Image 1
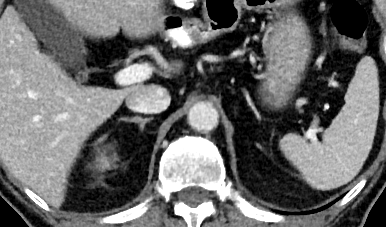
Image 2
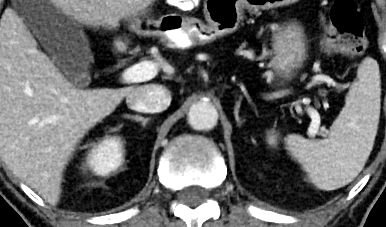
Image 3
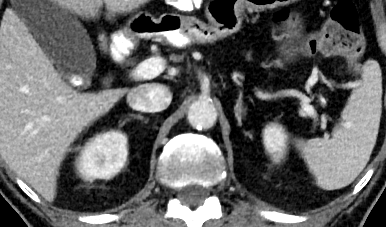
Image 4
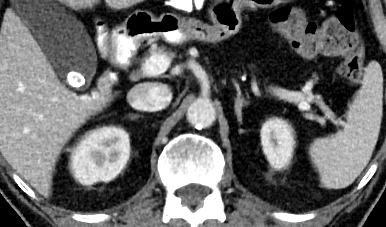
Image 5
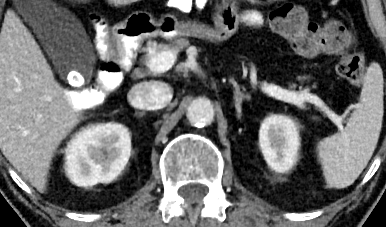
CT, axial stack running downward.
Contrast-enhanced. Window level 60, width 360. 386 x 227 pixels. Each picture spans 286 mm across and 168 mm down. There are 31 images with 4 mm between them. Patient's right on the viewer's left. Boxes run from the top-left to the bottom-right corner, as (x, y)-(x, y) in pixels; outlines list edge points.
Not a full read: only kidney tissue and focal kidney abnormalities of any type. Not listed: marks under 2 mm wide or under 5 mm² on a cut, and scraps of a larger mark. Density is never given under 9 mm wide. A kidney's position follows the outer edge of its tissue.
The right kidney comes into view on image 1. Left kidney: first seen on image 2. Image 2: right kidney (84, 134)-(126, 176) and left kidney (264, 128)-(281, 149). Images 1 to 5: no lesion recorded.
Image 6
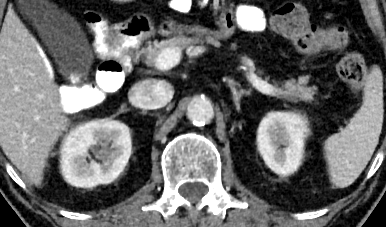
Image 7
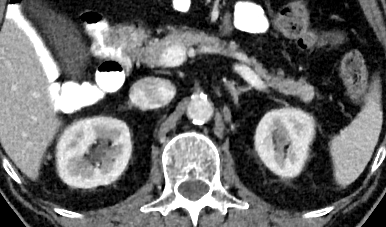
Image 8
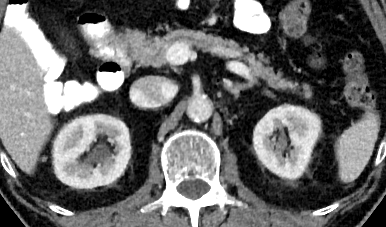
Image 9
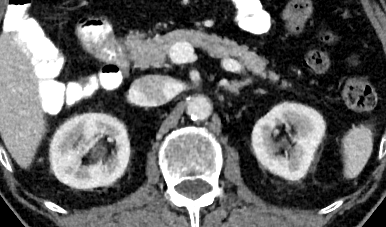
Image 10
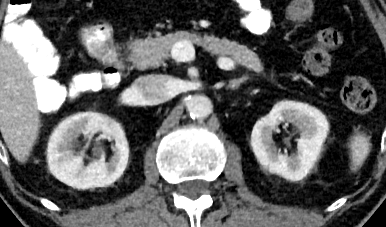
Image 6: right kidney (59, 117)-(134, 190) and left kidney (255, 110)-(313, 179). No lesion is marked on images 6 to 10.
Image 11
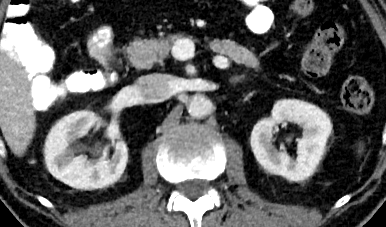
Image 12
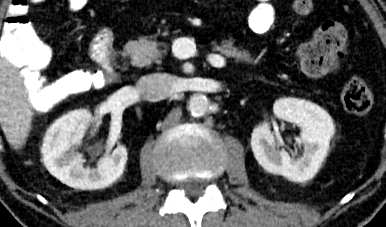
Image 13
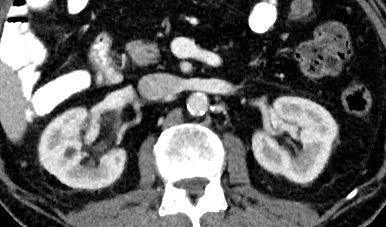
Image 12: right kidney (40, 107)-(129, 192) and left kidney (248, 95)-(337, 184). The right kidney shows a lesion that goes on past image 13.
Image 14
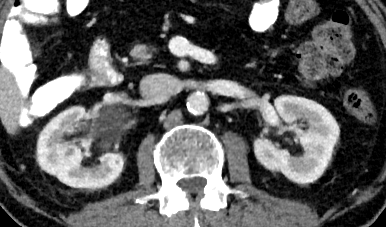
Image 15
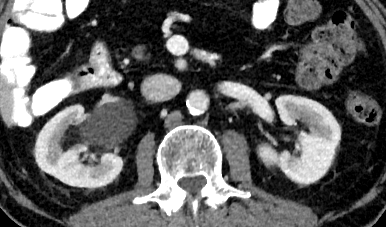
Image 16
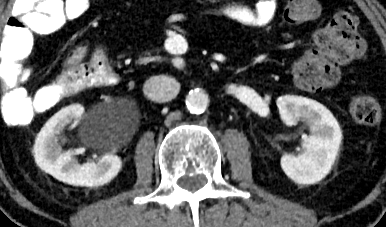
On image 16, right kidney (30, 102)-(123, 190) and left kidney (275, 92)-(344, 187). 11 x 8 mm lesion of the right kidney, mid portion, seen from image 13 to 14; on image 13 it is at (63, 146)-(78, 160).
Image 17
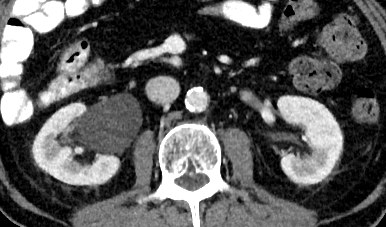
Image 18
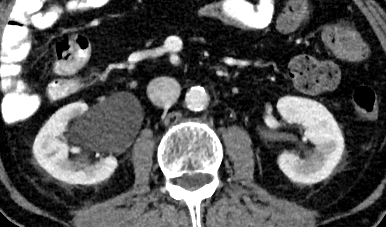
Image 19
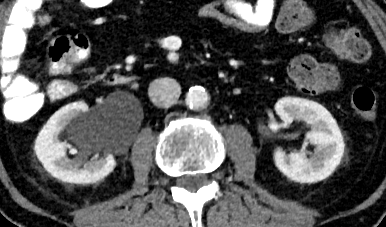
On image 17, right kidney (30, 101)-(121, 187) and left kidney (276, 93)-(345, 187). Images 17 to 19: no lesion recorded.
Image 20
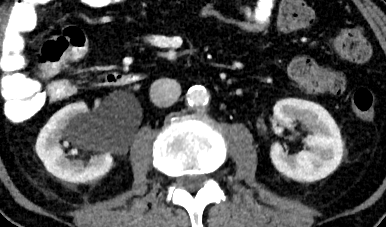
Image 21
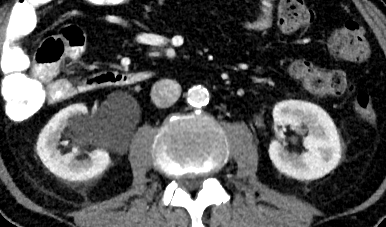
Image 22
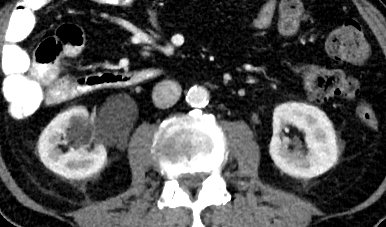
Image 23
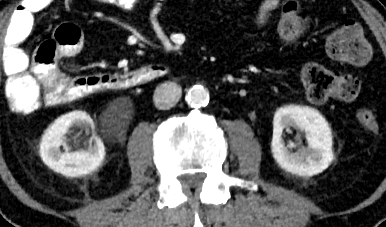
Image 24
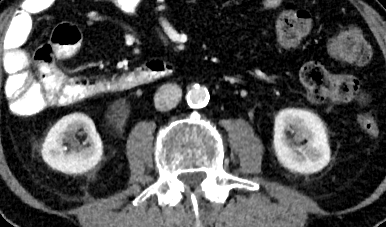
On image 23, right kidney (38, 109)-(106, 179) and left kidney (269, 103)-(336, 179). No lesion is marked on images 20 to 24.
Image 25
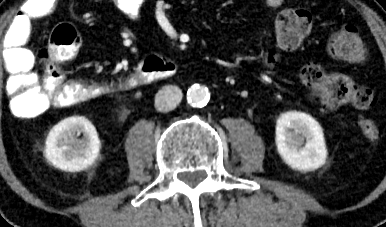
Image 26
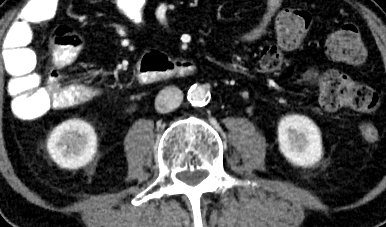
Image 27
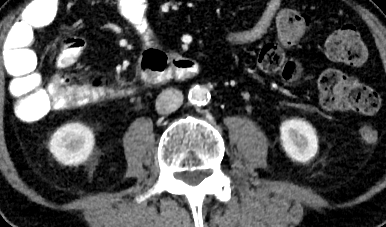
Image 27: right kidney (48, 119)-(96, 167) and left kidney (279, 117)-(319, 164). No lesion is marked on images 25 to 27.
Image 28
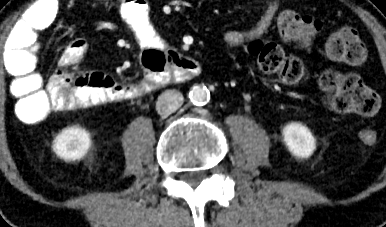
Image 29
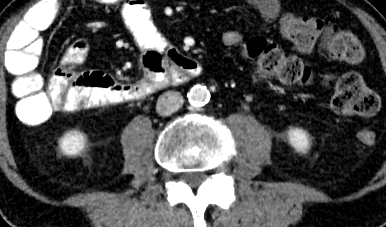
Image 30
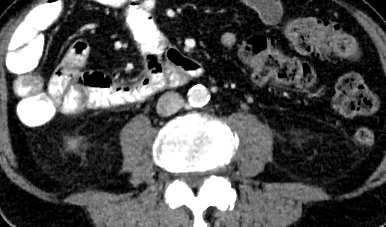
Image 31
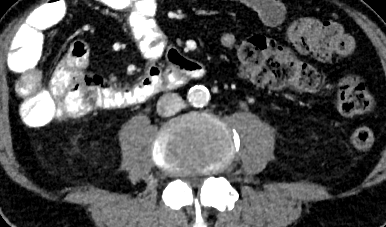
On image 29, right kidney (59, 128)-(88, 157) and left kidney (286, 126)-(314, 155). No lesion is marked on images 28 to 31. Left kidney: last seen on image 29. Right kidney: last seen on image 29.
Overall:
Right kidney: about 12 cm long, about 180 mL of kidney tissue, one marked lesion seen on these images.
Left kidney: about 11.5 cm long, about 180 mL of kidney tissue, no marked lesions.